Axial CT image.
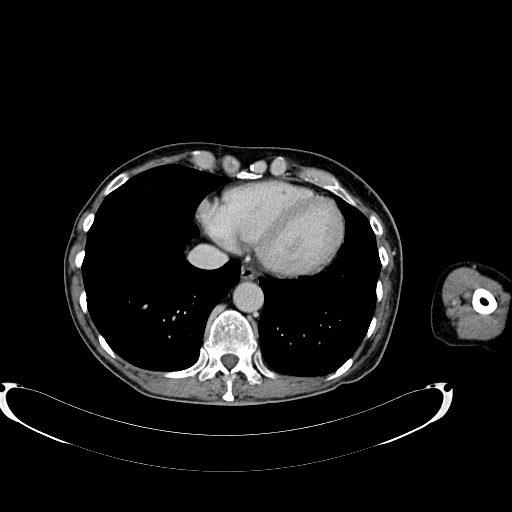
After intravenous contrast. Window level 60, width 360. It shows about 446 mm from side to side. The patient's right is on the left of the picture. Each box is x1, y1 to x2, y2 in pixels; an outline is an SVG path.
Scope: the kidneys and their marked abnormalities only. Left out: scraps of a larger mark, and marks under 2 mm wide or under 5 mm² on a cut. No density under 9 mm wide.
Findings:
This slice is about 6 cm above the level of the kidneys and shows no kidney.